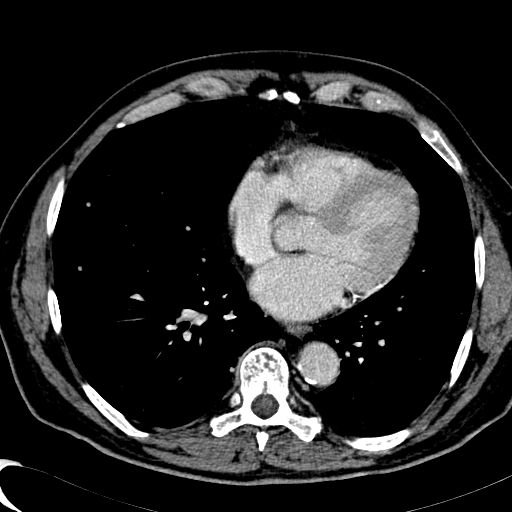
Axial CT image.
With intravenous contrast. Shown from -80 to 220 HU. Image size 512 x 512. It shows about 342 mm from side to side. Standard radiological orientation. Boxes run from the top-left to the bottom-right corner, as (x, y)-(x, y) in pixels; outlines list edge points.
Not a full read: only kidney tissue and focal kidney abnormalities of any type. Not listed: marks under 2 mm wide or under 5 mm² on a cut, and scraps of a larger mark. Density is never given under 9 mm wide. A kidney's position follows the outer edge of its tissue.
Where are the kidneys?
The slice lies above the level of the kidneys, by about 10 cm; no kidney tissue is cut.
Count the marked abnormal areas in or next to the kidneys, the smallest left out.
None.